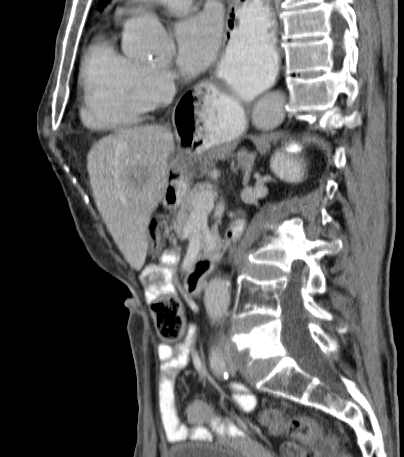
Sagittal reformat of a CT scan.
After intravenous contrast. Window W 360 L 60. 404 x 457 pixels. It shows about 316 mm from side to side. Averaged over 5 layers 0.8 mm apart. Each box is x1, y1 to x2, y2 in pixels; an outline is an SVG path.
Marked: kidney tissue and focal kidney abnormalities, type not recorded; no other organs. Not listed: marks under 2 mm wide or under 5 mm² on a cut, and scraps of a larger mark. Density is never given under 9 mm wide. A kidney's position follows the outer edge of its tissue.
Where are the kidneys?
Left kidney tissue: x1=269 y1=147 x2=307 y2=186.
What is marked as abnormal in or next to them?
The left kidney shows no marked abnormality here.